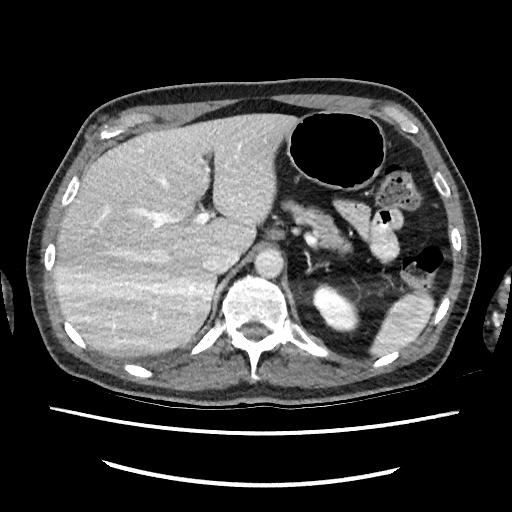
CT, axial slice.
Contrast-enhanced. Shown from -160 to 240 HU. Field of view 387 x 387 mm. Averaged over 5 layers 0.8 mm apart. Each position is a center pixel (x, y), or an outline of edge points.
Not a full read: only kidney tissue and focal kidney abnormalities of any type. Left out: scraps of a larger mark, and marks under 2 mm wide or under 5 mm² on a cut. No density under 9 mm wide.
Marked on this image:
The right kidney is not seen on this cut. Left kidney tissue: outline (323, 289) (334, 290) (342, 299) (344, 299) (346, 302) (352, 304) (355, 307) (357, 315) (357, 323) (355, 327) (351, 329) (337, 329) (333, 328) (325, 321) (314, 302) (316, 292) (320, 292), at the level of its upper pole.
No focal abnormality is marked in the left kidney on this image.